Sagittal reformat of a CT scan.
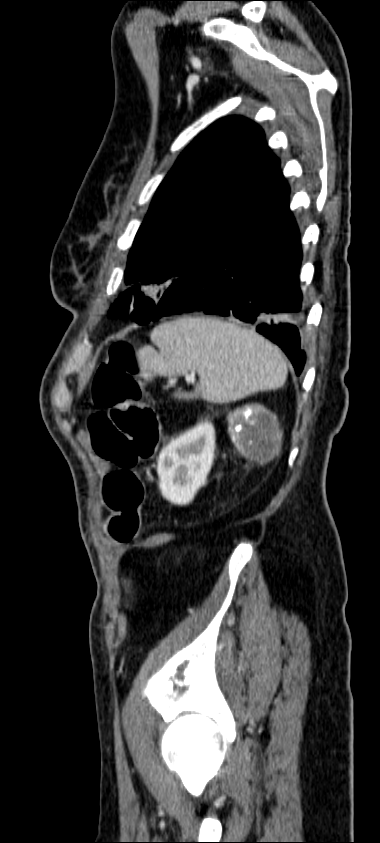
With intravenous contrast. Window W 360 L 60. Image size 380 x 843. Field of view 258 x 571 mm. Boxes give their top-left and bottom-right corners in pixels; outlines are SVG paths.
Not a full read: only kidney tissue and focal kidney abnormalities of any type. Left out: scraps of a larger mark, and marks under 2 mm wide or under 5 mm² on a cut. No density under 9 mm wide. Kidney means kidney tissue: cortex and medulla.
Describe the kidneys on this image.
Left kidney x1=157 y1=423 x2=217 y2=507.
43 x 37 mm focal abnormality of the left kidney, posterior part, outline M248 403H259L269 412H275V415L281 425L280 429L283 439L280 442L281 451L275 458L267 460L263 463H254L250 460H246V458L243 455L244 453L240 449H237V446L233 444V438L231 433L228 431L230 428V426L227 416L238 409L241 405H246Z; on this cut it lies apart from the kidney tissue, which it reaches on other slices; attenuation near 65 HU, partly over 300 HU.